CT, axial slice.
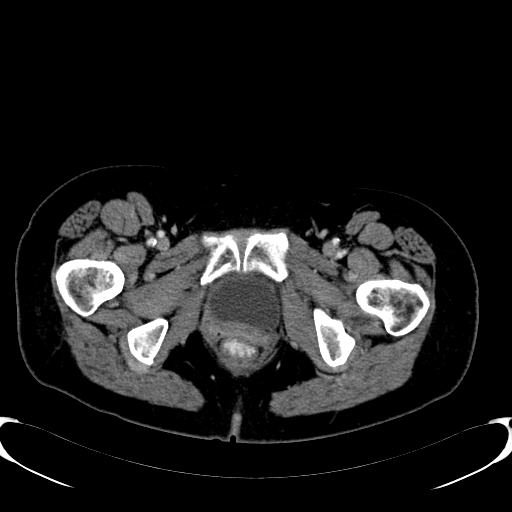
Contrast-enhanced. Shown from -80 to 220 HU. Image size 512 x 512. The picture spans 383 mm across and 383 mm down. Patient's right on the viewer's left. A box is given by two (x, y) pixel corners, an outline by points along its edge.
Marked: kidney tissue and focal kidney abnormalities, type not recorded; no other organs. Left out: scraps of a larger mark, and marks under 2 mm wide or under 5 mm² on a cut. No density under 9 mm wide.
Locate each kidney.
No kidney is on this slice, which lies about 19 cm below the level of the kidneys.
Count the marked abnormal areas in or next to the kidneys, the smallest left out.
None.